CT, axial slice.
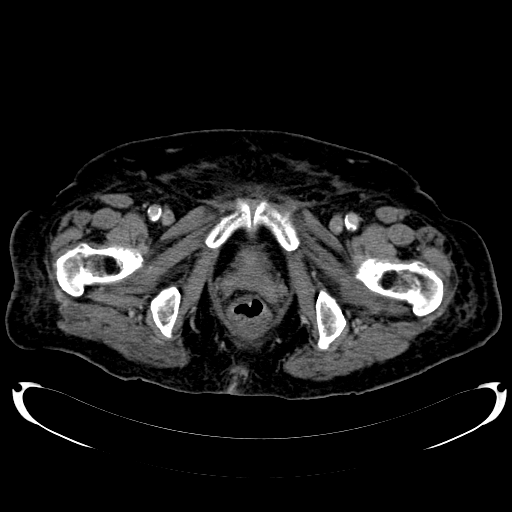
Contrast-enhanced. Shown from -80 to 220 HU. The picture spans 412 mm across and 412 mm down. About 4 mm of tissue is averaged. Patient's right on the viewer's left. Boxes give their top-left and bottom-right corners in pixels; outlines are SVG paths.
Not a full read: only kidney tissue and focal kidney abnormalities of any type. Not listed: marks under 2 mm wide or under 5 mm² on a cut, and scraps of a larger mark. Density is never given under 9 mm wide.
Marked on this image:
The slice lies below the level of the kidneys, by about 18 cm; no kidney tissue is cut.